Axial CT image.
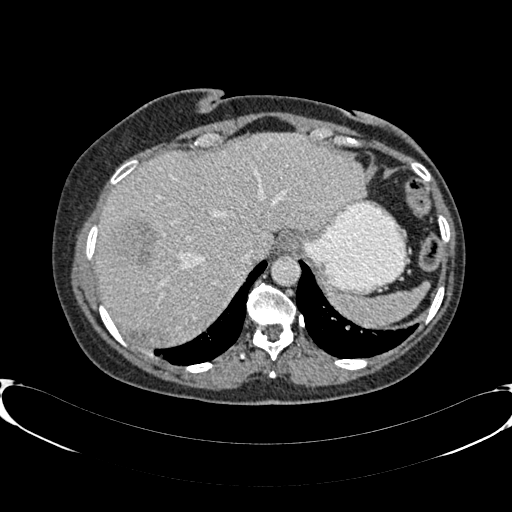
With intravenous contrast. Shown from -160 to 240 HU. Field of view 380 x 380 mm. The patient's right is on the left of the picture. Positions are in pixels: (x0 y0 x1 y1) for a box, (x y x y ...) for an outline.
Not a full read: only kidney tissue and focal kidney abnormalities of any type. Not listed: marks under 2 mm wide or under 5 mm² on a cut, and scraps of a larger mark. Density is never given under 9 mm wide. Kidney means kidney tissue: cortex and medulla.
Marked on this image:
The slice lies above the level of the kidneys, by less than 3 cm; no kidney tissue is cut.